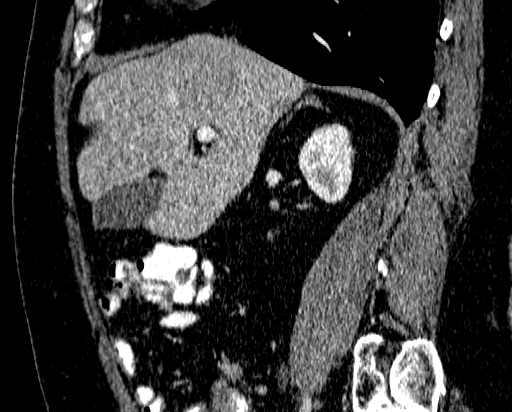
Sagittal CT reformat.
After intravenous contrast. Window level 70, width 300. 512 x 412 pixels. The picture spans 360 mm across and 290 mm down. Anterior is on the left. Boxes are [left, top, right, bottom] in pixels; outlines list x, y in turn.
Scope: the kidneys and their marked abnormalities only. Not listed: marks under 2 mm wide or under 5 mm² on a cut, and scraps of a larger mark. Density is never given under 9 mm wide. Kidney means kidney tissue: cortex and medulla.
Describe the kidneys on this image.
Right kidney tissue: outline [331, 124, 340, 124, 343, 126, 347, 132, 348, 139, 351, 145, 350, 179, 348, 181, 347, 190, 343, 198, 335, 203, 328, 203, 317, 196, 310, 188, 300, 168, 300, 154, 306, 141, 314, 132, 323, 126, 329, 126].
No focal abnormality is marked in the right kidney on this image.